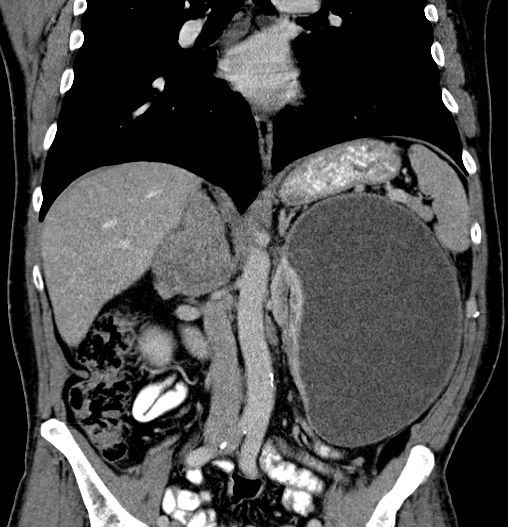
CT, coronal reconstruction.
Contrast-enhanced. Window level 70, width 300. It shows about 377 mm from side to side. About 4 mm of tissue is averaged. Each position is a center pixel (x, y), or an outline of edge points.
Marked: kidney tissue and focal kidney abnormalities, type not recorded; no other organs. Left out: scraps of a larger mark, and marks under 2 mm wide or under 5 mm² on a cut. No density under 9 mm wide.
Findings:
Right kidney tissue: outline (150, 330) (156, 331) (161, 335) (169, 336) (174, 341) (176, 347) (168, 360) (164, 362) (158, 362) (145, 355) (139, 349) (139, 345) (142, 341) (143, 337). Left kidney tissue: outline (283, 255) (288, 258) (295, 268) (303, 287) (302, 305) (299, 314) (299, 325) (296, 337) (298, 344) (300, 374) (303, 380) (303, 387) (306, 390) (306, 393) (303, 395) (306, 399) (305, 402) (302, 401) (294, 384) (288, 367) (286, 355) (285, 330) (276, 321) (276, 318) (274, 316) (274, 305) (272, 303) (271, 285) (275, 272) (282, 260).
- The left kidney has an abnormality of 18.9 x 13.6 cm, outline (355, 193) (369, 193) (378, 196) (383, 196) (407, 209) (428, 228) (456, 274) (462, 301) (462, 339) (454, 369) (445, 386) (432, 404) (420, 415) (420, 417) (409, 425) (404, 426) (378, 442) (367, 445) (361, 445) (353, 448) (338, 446) (326, 441) (307, 421) (305, 409) (306, 400) (303, 395) (306, 392) (306, 391) (303, 388) (303, 381) (300, 375) (298, 345) (296, 339) (299, 323) (299, 313) (302, 304) (303, 288) (295, 269) (284, 253) (295, 224) (298, 219) (308, 209) (320, 201) (324, 201) (334, 196); about 15 HU inside, near water density.
The right kidney shows no marked abnormality here.